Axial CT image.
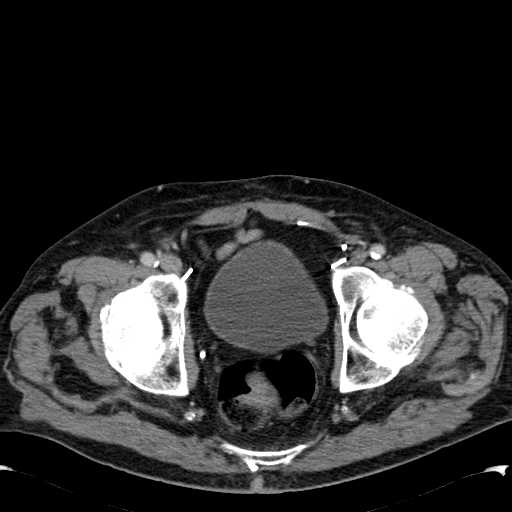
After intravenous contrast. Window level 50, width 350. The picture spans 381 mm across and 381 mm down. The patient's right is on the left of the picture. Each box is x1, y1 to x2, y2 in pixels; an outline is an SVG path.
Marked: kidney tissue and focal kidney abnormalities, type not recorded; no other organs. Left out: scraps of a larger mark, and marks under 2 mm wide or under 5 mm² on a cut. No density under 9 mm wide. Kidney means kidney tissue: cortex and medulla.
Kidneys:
This slice is about 17 cm below the level of the kidneys and shows no kidney.